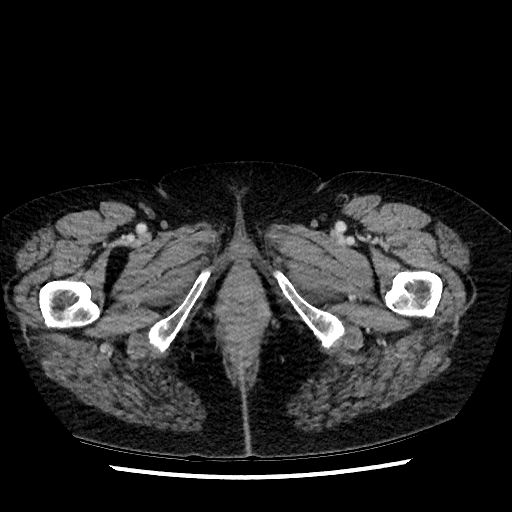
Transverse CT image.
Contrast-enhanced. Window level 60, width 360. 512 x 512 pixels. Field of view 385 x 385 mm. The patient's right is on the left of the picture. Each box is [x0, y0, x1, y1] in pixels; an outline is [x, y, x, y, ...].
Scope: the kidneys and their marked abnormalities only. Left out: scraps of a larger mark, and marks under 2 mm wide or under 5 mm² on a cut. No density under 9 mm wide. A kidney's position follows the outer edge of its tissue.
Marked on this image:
No kidney is on this slice, which lies about 24 cm below the level of the kidneys.